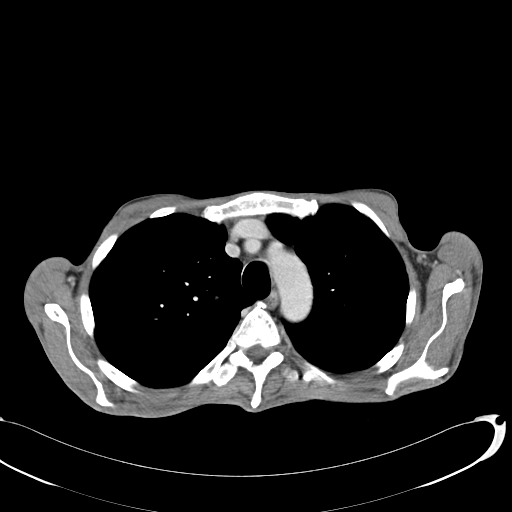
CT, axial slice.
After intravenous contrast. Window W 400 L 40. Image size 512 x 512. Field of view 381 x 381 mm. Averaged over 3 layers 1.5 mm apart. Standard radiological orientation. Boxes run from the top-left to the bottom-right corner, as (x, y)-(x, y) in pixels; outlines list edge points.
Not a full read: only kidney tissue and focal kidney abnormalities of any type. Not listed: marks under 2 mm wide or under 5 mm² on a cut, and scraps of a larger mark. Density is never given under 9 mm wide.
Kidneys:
This slice is roughly 26 cm above the level of the kidney and shows no kidney.